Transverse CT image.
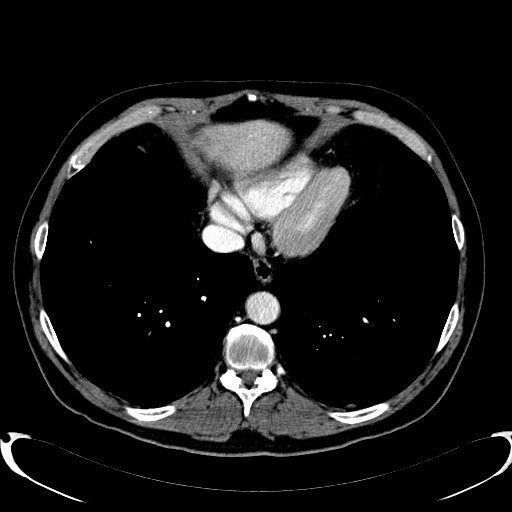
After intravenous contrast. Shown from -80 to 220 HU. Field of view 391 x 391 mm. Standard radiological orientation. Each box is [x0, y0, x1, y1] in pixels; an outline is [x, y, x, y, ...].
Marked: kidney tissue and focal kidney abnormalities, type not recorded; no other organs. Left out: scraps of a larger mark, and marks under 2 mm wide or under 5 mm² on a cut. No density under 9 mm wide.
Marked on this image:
The slice lies above the level of the kidney, by about 9 cm; no kidney tissue is cut.